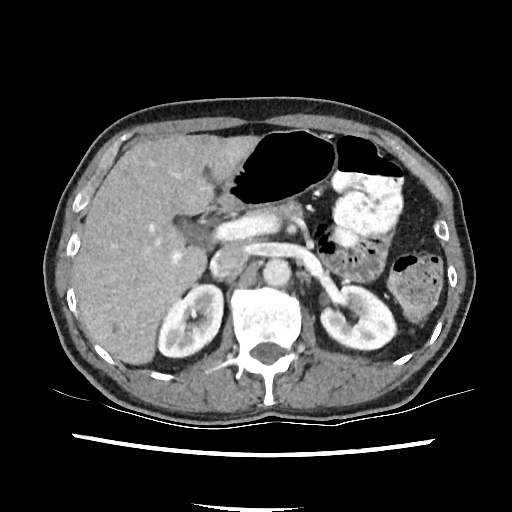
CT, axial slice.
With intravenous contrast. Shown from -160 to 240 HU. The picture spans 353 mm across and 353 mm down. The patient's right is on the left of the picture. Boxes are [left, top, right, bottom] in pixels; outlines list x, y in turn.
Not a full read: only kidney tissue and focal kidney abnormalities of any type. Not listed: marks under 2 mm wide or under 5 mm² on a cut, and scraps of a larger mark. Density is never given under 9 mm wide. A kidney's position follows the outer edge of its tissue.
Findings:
Right kidney tissue: outline [205, 284, 212, 284, 213, 286, 218, 288, 223, 295, 224, 314, 218, 332, 206, 345, 204, 345, 200, 350, 194, 352, 193, 354, 184, 357, 167, 357, 160, 351, 160, 332, 162, 323, 164, 322, 165, 315, 167, 314, 170, 307, 177, 300, 183, 299, 194, 287, 204, 286]. Left kidney tissue: outline [347, 285, 364, 287, 369, 292, 373, 293, 378, 299, 380, 299, 392, 313, 393, 320, 395, 321, 396, 325, 396, 334, 383, 347, 376, 350, 357, 350, 356, 348, 345, 347, 343, 344, 336, 341, 333, 336, 329, 335, 325, 327, 323, 326, 321, 315, 323, 310, 325, 309, 332, 309, 335, 312, 341, 313, 352, 325, 354, 325, 360, 319, 358, 318, 358, 314, 350, 305, 351, 305, 344, 303, 342, 298, 340, 304, 340, 290, 342, 289, 342, 287].
No focal lesion is recorded in either kidney on this cut.